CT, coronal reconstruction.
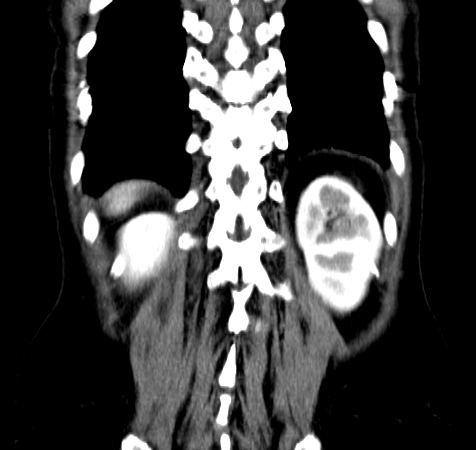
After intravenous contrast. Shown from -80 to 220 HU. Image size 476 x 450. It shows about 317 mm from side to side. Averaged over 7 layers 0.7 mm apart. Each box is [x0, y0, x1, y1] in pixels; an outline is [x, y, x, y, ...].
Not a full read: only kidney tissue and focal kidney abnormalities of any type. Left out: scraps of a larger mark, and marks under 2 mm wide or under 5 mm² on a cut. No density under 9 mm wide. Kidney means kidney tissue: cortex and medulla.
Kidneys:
The right renal parenchyma is at [118, 211, 172, 284]. Left kidney [295, 174, 383, 313].
No focal abnormality is marked in either kidney on this image.